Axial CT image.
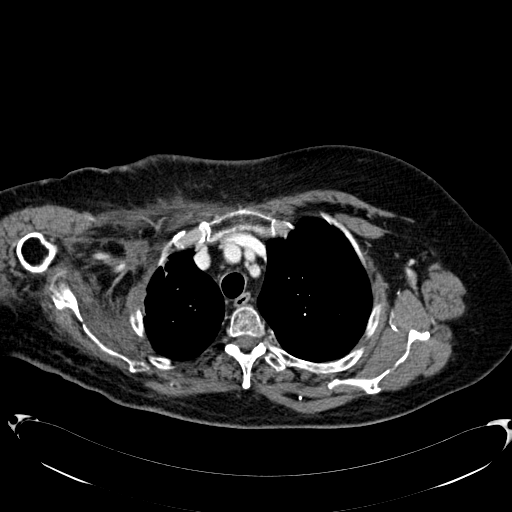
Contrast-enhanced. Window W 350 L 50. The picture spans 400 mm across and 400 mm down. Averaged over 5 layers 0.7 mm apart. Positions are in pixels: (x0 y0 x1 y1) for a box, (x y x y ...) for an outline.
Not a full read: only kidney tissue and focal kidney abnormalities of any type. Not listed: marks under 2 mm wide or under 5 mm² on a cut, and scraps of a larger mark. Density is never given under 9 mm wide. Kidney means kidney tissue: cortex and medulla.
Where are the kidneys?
The slice lies above the level of the kidneys, by roughly 21 cm; no kidney tissue is cut.
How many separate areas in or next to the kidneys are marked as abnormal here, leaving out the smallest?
None.